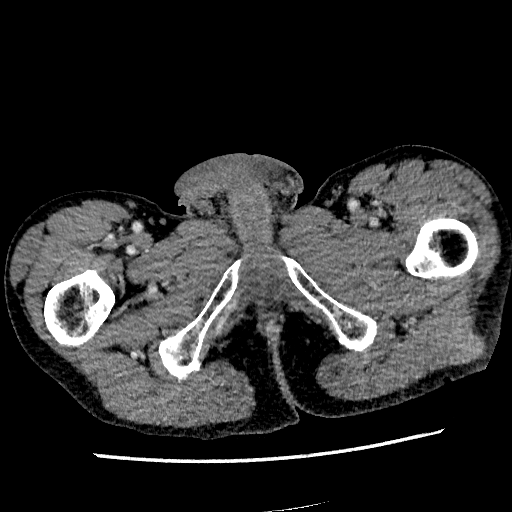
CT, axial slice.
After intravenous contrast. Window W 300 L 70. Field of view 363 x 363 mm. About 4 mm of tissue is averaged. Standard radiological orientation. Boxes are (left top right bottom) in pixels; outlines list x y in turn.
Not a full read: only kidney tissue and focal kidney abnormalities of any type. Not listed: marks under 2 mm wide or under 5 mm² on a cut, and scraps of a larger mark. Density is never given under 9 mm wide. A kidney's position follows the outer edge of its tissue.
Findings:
The slice lies below the level of the kidneys, by about 21 cm; no kidney tissue is cut.